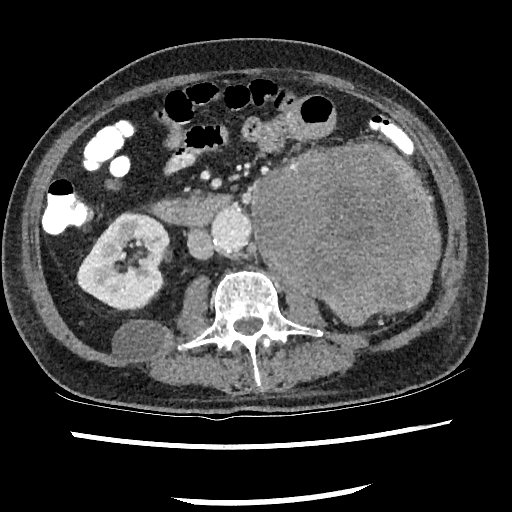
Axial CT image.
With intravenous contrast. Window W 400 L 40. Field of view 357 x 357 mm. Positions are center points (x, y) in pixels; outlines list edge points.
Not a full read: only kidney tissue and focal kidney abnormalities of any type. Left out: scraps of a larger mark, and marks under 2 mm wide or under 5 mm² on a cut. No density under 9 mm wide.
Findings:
Right kidney tissue: outline (125, 214) (142, 215) (143, 217) (149, 217) (153, 219) (154, 221) (161, 224) (163, 230) (169, 237) (168, 252) (166, 253) (165, 257) (162, 259) (158, 266) (158, 269) (161, 272) (165, 284) (163, 285) (162, 290) (153, 299) (151, 303) (143, 308) (139, 308) (138, 310) (119, 310) (118, 308) (110, 307) (109, 305) (93, 297) (91, 294) (86, 293) (84, 290) (82, 290) (82, 288) (79, 285) (79, 282) (77, 281) (77, 274) (79, 273) (80, 267) (82, 266) (83, 261) (86, 259) (87, 255) (95, 246) (96, 242) (116, 219). On the left, this cut meets only the abnormality; it joins the kidney tissue on other slices.
| Finding | Site and notes | Size | Density | Location |
|---|---|---|---|---|
| abnormality, left kidney | - | 140 by 123 mm | about 55 HU inside | outline (370, 140) (380, 141) (384, 144) (395, 148) (416, 169) (427, 192) (438, 222) (439, 231) (441, 233) (441, 249) (439, 251) (438, 259) (428, 284) (425, 296) (418, 306) (401, 312) (378, 312) (370, 315) (364, 320) (366, 323) (363, 325) (354, 326) (345, 323) (340, 315) (326, 302) (309, 297) (308, 295) (305, 295) (281, 283) (259, 244) (252, 208) (254, 195) (261, 181) (266, 176) (279, 169) (292, 159) (298, 158) (306, 150) (332, 148) (336, 146) (346, 147) (361, 144) |